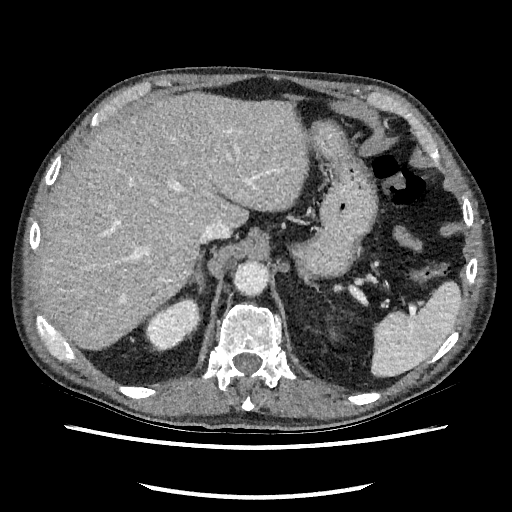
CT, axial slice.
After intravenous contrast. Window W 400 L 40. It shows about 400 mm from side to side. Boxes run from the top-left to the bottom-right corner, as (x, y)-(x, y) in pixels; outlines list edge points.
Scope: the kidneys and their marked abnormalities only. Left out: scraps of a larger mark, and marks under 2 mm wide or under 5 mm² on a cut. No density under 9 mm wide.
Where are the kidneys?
Right kidney (144, 298)-(202, 351), at the level of its upper pole. Left kidney (327, 327)-(341, 342).
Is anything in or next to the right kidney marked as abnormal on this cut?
No. No focal abnormality is marked in the right kidney on this image.
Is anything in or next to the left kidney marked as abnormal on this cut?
No. No abnormality is recorded in the left kidney on this cut.